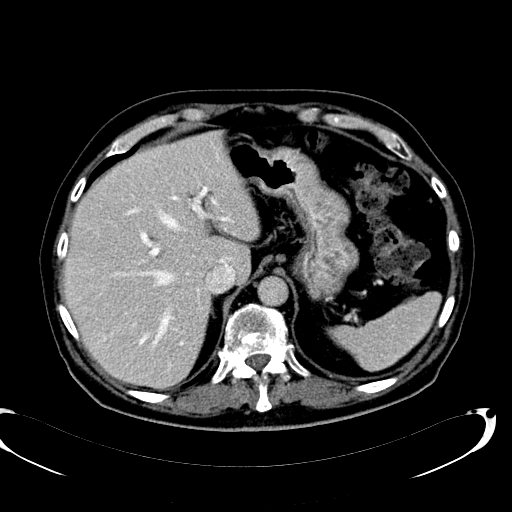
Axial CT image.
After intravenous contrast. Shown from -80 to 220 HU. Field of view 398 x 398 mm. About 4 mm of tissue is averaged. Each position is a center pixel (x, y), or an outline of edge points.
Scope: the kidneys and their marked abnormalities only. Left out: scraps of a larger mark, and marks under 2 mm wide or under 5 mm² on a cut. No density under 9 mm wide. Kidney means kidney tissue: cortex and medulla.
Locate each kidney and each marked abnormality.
The slice lies above the level of the kidneys, by about 3 cm; no kidney tissue is cut.